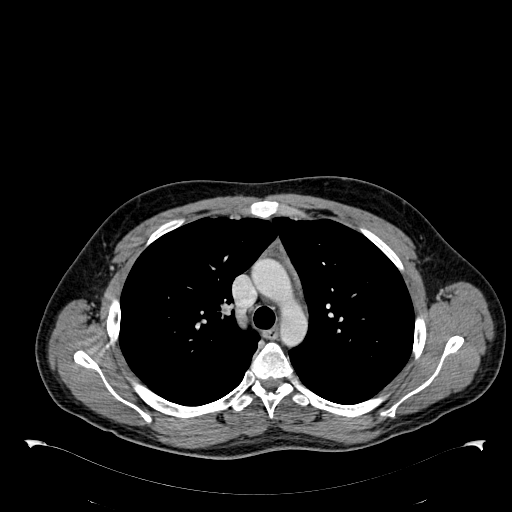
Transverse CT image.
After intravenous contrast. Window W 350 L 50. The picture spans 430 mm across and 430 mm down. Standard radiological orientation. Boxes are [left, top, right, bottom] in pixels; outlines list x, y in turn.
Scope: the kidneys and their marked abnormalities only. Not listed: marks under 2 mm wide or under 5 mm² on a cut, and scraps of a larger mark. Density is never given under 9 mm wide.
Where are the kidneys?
This slice is roughly 19 cm above the level of the kidneys and shows no kidney.
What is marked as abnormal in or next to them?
None.